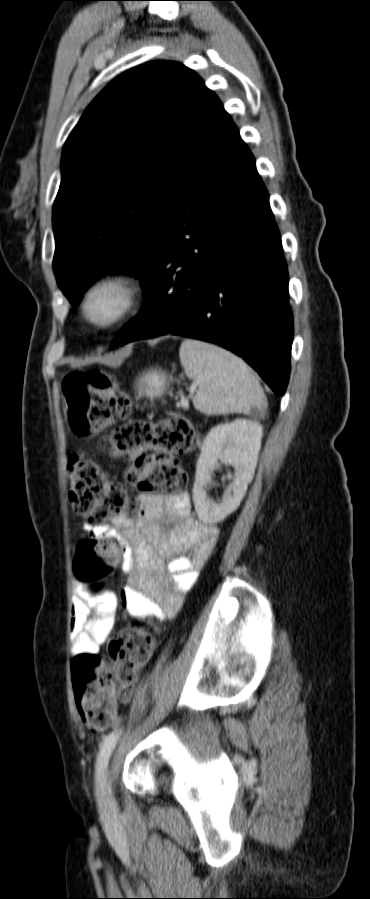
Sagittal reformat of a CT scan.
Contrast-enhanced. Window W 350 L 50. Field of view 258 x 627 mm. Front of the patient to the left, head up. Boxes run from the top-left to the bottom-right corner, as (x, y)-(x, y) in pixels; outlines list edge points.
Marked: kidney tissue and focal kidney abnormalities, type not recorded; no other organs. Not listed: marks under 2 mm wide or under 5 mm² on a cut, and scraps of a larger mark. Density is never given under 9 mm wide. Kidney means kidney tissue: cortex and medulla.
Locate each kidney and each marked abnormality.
Left kidney tissue: outline (237, 419) (256, 420) (262, 425) (263, 433) (261, 450) (258, 462) (256, 464) (255, 474) (246, 492) (246, 495) (238, 508) (217, 526) (212, 527) (199, 520) (193, 502) (193, 485) (196, 475) (197, 461) (207, 434) (217, 425) (228, 423).
The left kidney shows no marked focal abnormality here.